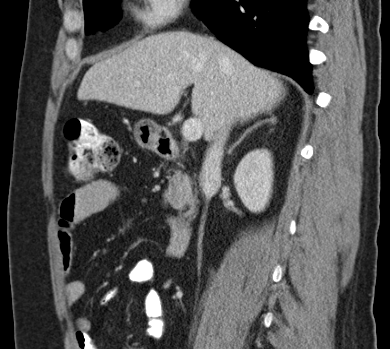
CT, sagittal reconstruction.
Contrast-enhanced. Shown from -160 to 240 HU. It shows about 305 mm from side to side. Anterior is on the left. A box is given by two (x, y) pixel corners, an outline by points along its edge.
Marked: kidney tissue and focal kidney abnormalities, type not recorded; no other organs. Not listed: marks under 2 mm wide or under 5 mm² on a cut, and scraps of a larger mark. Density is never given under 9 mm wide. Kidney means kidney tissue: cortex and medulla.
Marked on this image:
Right kidney tissue: outline (255, 149) (266, 149) (270, 153) (272, 157) (273, 169) (272, 189) (270, 192) (269, 200) (267, 205) (260, 212) (252, 212) (245, 206) (237, 192) (234, 182) (234, 174) (238, 164) (248, 153).
The right kidney shows no marked lesion here.